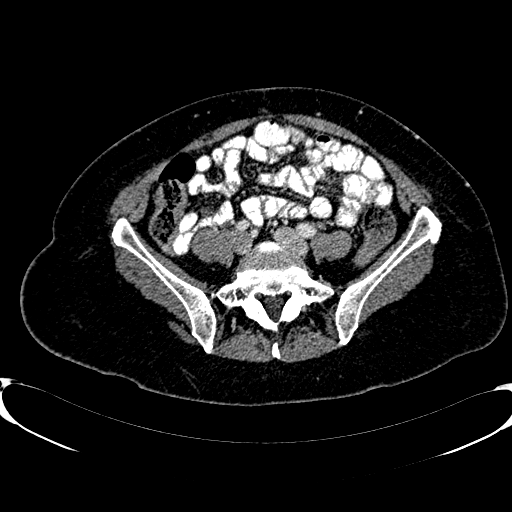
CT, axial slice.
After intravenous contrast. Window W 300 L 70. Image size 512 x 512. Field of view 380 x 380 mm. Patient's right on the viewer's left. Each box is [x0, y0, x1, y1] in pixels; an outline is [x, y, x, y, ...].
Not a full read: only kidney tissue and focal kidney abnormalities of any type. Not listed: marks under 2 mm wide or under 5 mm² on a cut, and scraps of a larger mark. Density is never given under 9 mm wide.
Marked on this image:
The slice lies below the level of the kidneys, by about 6 cm; no kidney tissue is cut.